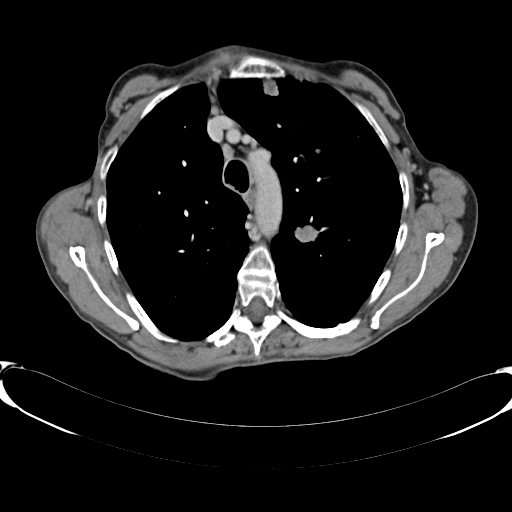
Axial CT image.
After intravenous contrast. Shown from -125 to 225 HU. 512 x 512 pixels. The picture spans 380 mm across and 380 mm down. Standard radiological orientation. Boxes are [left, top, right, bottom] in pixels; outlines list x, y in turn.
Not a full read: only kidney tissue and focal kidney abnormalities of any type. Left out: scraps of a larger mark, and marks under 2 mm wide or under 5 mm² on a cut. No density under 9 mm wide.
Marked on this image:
No kidney is on this slice, which lies roughly 16 cm above the level of the kidneys.